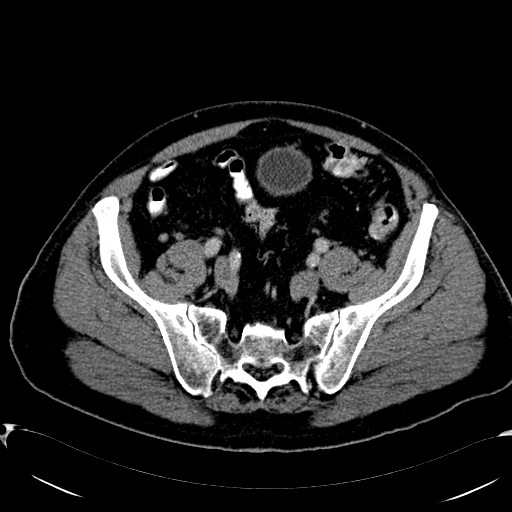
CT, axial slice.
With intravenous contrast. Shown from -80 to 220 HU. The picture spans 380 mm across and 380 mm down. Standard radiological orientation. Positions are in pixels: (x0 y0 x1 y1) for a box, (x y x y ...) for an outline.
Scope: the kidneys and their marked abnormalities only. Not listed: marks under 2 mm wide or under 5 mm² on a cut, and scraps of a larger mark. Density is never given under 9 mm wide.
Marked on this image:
The slice lies below the level of the kidney, by roughly 10 cm; no kidney tissue is cut.